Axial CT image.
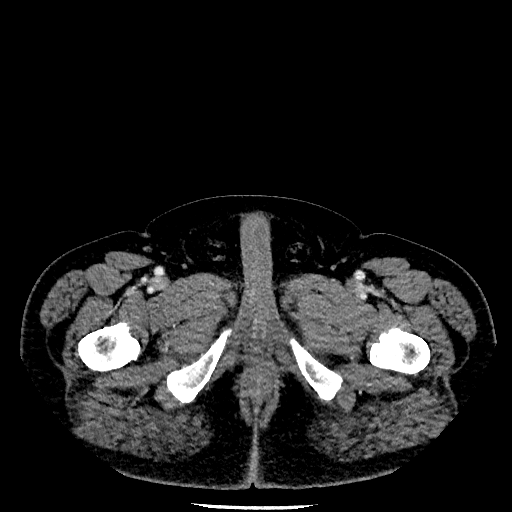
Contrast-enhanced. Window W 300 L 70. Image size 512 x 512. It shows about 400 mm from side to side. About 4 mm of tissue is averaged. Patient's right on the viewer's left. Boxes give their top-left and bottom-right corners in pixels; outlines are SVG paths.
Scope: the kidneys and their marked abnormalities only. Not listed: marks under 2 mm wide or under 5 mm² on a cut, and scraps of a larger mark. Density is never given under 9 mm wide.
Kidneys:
The slice lies below the level of the kidney, by about 21 cm; no kidney tissue is cut.